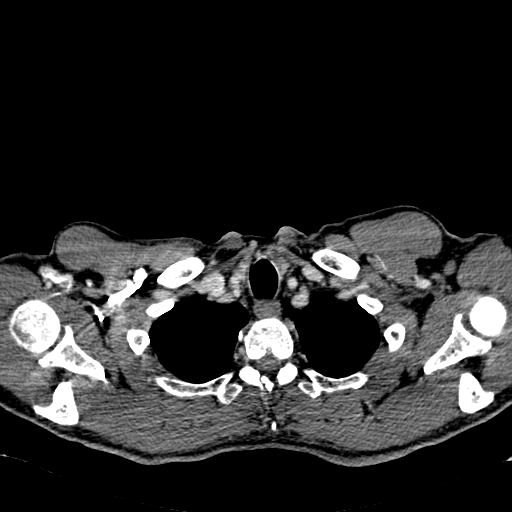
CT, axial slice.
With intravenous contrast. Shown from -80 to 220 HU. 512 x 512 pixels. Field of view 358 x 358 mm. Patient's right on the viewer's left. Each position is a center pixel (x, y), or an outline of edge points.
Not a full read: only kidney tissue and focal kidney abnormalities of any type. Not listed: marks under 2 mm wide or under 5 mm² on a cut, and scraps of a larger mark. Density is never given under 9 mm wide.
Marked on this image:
No kidney is on this slice, which lies about 26 cm above the level of the kidney.